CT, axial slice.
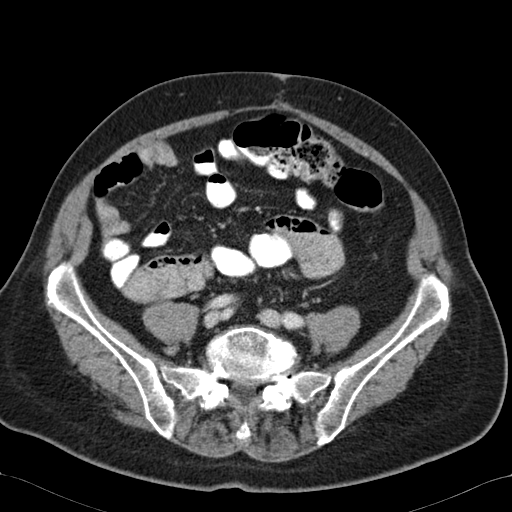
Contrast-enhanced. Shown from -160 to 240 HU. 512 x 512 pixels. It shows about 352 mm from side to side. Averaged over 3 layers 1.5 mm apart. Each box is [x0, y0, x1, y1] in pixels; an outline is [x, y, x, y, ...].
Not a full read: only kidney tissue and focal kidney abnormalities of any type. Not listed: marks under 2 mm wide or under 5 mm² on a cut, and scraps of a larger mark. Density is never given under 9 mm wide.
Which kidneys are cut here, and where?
No kidney is on this slice, which lies roughly 5 cm below the level of the kidney.
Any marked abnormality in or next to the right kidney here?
No.
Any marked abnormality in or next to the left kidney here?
No.